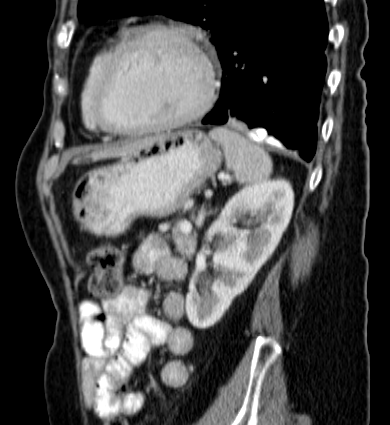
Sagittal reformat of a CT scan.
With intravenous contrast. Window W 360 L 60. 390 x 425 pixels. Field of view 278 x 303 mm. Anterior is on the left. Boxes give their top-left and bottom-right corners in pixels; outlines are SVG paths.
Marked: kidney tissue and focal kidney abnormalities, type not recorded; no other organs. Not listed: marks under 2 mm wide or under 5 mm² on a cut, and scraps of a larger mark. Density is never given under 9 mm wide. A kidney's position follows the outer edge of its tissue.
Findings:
Left kidney tissue: outline M276 179H283L287 181L292 188L294 196L292 215L288 226L283 233L278 245L272 255L255 275L250 284L241 294L237 296L221 318L212 326H209L207 328H195L188 320L185 311L186 295L195 290L202 291L208 289L216 276V270L213 265V256L217 246L215 244L209 246L206 242V235L209 228L220 219V214L227 202L243 188Z.
The left kidney shows no marked focal lesion here.